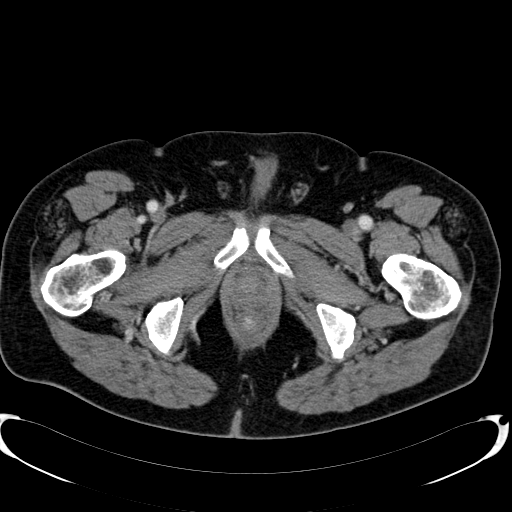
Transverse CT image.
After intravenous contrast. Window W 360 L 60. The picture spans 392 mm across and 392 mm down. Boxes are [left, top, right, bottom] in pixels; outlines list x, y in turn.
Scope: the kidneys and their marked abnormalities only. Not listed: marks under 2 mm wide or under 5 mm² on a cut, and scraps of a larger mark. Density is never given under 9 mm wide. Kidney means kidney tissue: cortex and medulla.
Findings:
The slice lies below the level of the kidneys, by about 18 cm; no kidney tissue is cut.